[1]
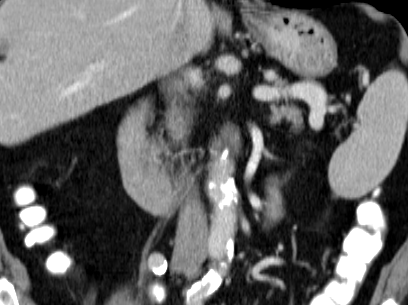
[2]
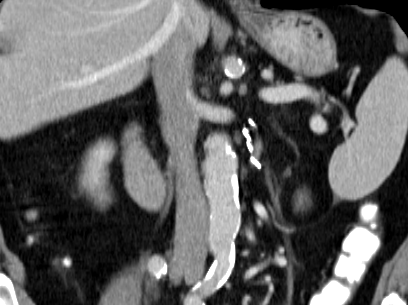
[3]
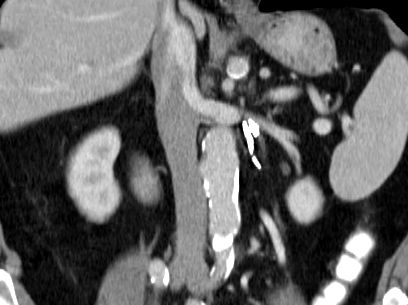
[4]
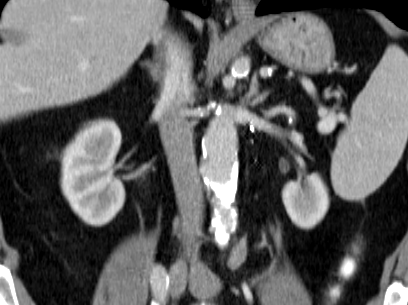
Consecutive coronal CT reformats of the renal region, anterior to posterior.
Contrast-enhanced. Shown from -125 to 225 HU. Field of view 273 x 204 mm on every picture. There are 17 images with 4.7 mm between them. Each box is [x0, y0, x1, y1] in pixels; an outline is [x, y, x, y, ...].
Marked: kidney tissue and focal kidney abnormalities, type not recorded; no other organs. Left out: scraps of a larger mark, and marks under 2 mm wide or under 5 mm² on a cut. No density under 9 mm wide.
Right kidney: first seen on image 2. Left kidney: first seen on image 3. On image 3, right kidney [66, 125, 122, 225] and left kidney [284, 176, 326, 227]. No focal lesion is marked on images 1 to 4.
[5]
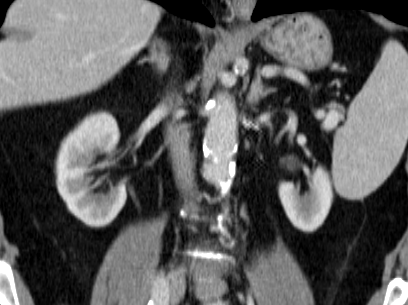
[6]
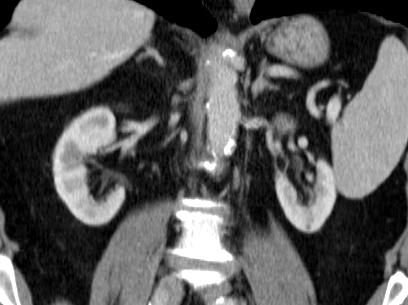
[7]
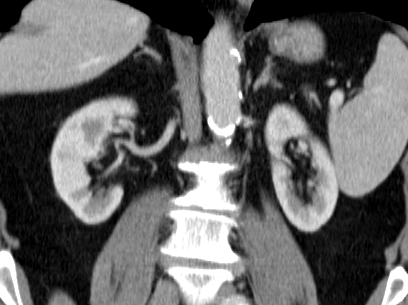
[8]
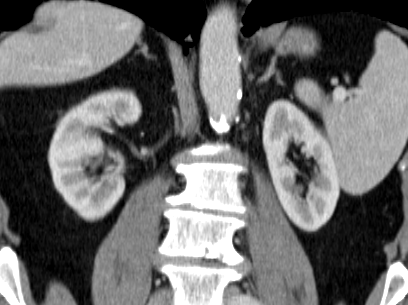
On image 8, right kidney [47, 88, 143, 222] and left kidney [261, 98, 341, 234].
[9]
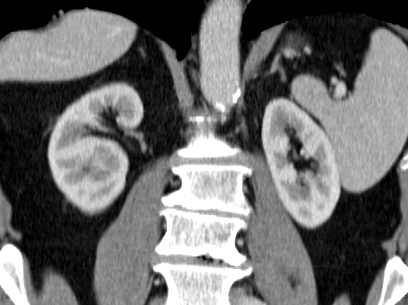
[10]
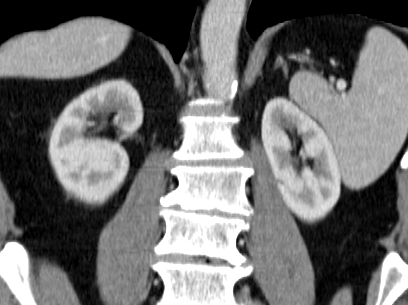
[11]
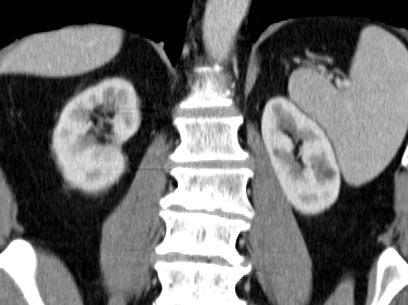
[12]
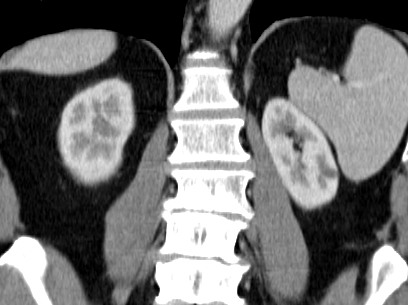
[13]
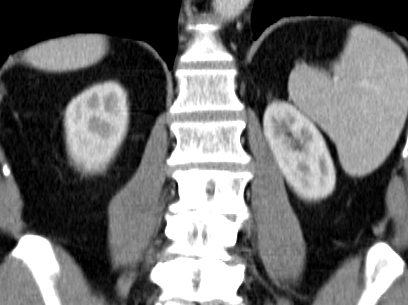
On image 11, right kidney [51, 74, 142, 195] and left kidney [259, 95, 342, 216]. Left renal focal lesion, seen on image 10, [278, 179, 284, 185]; smaller than 5 mm in this plane. The left kidney has a focal lesion of 0.9 x 0.8 cm, lateral middle third, seen from image 11 to 12; on image 11 it is at [321, 166, 336, 180].
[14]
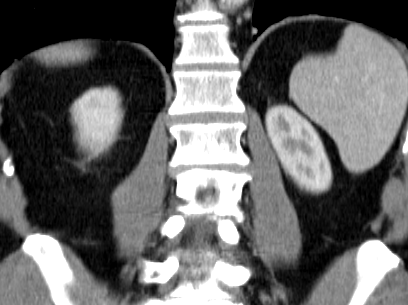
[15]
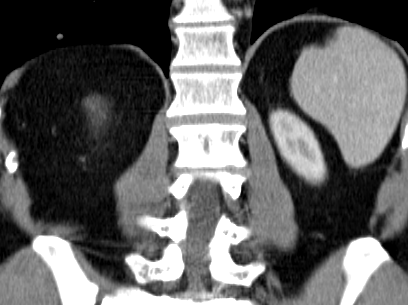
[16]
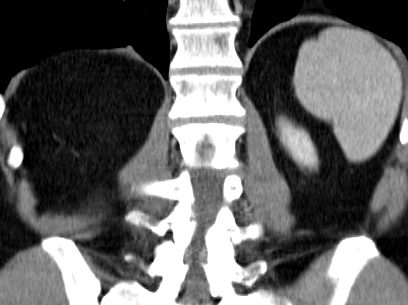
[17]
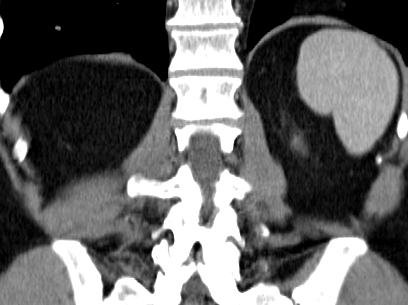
Images 14 to 17: no focal lesion recorded. Right kidney: last seen on image 14. The left kidney ends on image 16.
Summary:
Right kidney: about 10.5 cm long, about 140 mL of kidney tissue, no marked focal lesions.
The left kidney measures about 10 cm from pole to pole (tissue volume about 110 mL), with two marked focal lesions seen on these images.